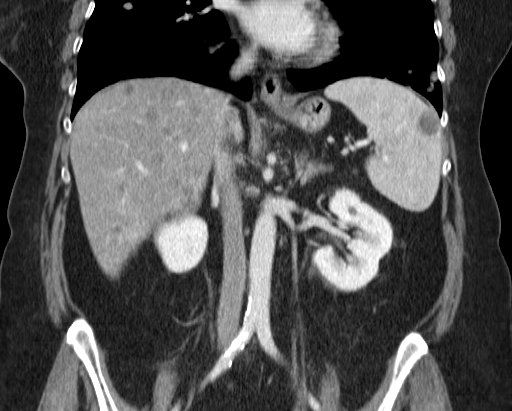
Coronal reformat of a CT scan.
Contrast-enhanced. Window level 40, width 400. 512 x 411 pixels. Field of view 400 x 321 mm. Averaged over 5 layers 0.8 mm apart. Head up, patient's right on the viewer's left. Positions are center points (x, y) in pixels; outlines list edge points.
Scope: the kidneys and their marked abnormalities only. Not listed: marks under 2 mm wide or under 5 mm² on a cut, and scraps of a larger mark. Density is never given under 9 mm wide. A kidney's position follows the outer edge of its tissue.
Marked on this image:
Right kidney tissue: outline (188, 217) (197, 217) (199, 219) (202, 219) (206, 224) (208, 237) (205, 251) (201, 260) (193, 269) (183, 273) (172, 272) (166, 266) (157, 246) (157, 233) (165, 223) (173, 223) (175, 221) (186, 219). Left kidney tissue: outline (341, 190) (351, 191) (363, 202) (383, 215) (388, 220) (392, 228) (393, 238) (391, 248) (380, 259) (378, 271) (374, 278) (364, 287) (349, 292) (338, 288) (336, 285) (333, 284) (320, 271) (313, 259) (316, 250) (325, 246) (332, 248) (334, 253) (345, 263) (348, 262) (348, 258) (352, 253) (350, 244) (352, 240) (359, 235) (359, 230) (356, 227) (344, 225) (338, 216) (334, 214) (330, 209) (331, 200) (337, 192).
Focal abnormality of the left kidney, 7 x 6 mm, at center (352, 211).
The right kidney shows no marked focal abnormality here.